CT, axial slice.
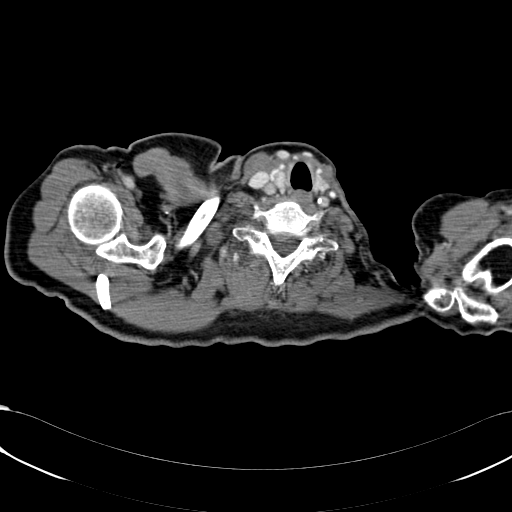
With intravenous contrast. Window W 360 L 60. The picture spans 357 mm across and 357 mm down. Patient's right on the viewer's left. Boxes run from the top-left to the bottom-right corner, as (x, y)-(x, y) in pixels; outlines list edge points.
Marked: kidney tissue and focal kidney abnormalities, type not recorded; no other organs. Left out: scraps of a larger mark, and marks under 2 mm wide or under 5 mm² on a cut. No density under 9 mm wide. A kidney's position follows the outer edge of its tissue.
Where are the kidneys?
This slice is roughly 29 cm above the level of the kidneys and shows no kidney.
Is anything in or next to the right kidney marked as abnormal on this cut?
No.
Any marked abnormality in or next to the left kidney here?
No.